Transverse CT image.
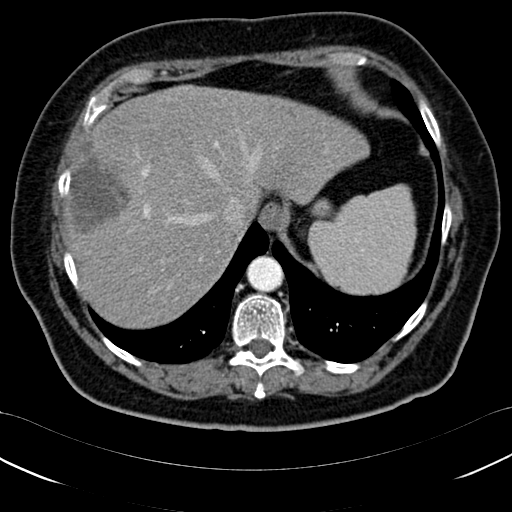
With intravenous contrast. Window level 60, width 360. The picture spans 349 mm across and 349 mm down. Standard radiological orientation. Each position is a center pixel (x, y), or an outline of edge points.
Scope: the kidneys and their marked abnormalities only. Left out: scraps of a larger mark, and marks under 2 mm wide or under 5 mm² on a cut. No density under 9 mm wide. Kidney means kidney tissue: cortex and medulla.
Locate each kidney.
The slice lies above the level of the kidneys, by less than 3 cm; no kidney tissue is cut.
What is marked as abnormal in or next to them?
None.